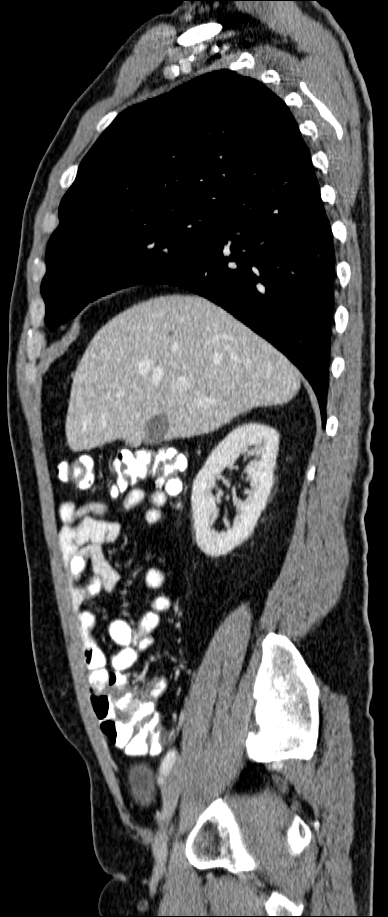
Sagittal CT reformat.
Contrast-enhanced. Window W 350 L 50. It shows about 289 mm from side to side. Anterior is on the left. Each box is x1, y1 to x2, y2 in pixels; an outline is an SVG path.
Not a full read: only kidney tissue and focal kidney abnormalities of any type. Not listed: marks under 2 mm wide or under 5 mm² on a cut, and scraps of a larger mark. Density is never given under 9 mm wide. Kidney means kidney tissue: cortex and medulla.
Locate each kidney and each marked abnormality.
The right renal parenchyma is at x1=189 y1=419 x2=281 y2=558.
The right kidney shows no marked abnormality here.